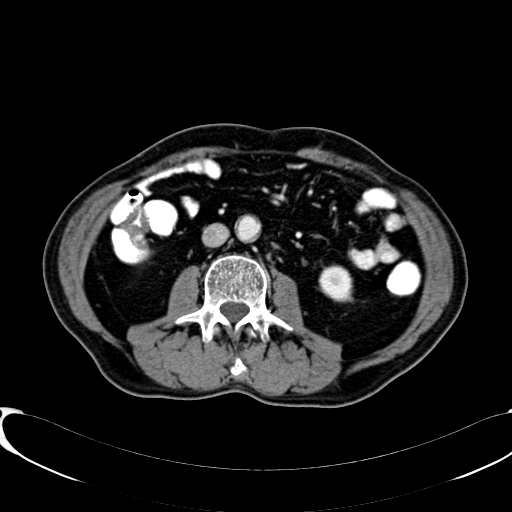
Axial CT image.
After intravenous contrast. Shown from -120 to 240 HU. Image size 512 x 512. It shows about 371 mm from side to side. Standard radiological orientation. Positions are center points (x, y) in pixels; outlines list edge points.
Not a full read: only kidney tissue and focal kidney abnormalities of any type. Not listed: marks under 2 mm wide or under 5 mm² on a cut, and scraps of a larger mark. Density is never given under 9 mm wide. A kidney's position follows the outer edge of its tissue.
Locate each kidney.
The right kidney ends at about this level. Left kidney tissue: outline (333, 265) (341, 266) (342, 268) (348, 270) (349, 275) (351, 276) (352, 279) (351, 299) (347, 299) (346, 301) (337, 301) (336, 299) (328, 297) (324, 293) (322, 288) (320, 287) (320, 276) (322, 275) (323, 270) (327, 268) (328, 266); the slice crosses its lower pole.
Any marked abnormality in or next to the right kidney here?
No.
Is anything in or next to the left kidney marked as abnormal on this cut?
No. The left kidney shows no marked focal abnormality here.